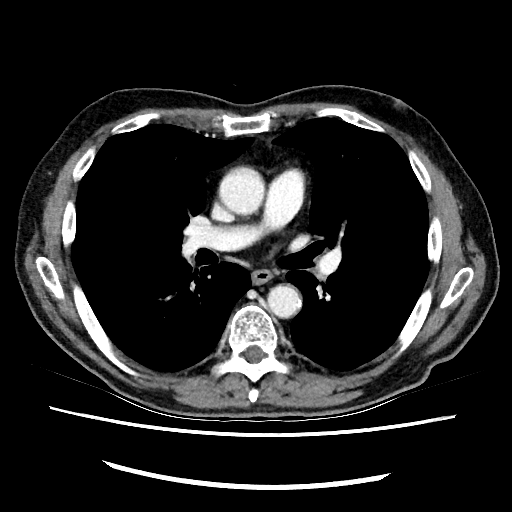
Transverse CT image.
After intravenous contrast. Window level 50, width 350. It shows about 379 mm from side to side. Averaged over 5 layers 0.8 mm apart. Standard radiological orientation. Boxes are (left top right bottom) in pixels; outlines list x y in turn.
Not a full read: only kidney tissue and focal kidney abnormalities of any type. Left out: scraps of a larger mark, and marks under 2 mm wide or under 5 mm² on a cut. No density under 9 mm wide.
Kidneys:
The slice lies above the level of the kidneys, by roughly 15 cm; no kidney tissue is cut.